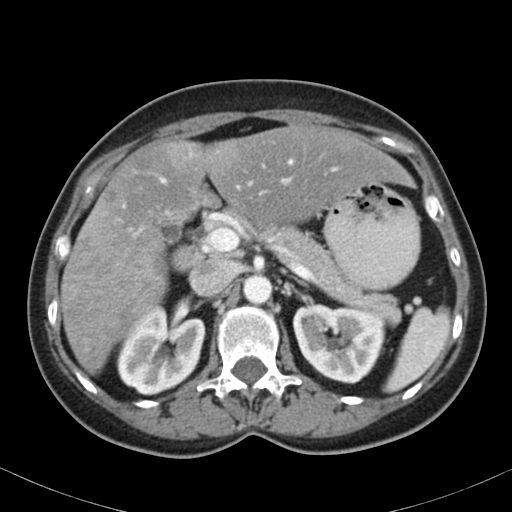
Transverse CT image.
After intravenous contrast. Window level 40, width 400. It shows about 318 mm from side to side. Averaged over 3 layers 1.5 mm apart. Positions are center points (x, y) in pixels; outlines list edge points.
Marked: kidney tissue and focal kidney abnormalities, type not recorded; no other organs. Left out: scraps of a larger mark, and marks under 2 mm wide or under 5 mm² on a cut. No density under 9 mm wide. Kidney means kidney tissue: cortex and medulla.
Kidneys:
Right kidney tissue: outline (158, 309) (164, 310) (166, 314) (166, 329) (168, 333) (176, 329) (185, 321) (198, 319) (201, 320) (205, 325) (205, 336) (202, 343) (198, 364) (188, 377) (165, 391) (156, 394) (141, 394) (134, 386) (127, 385) (120, 377) (118, 368) (119, 353) (124, 343) (138, 324) (147, 316). Left kidney tissue: outline (317, 305) (325, 306) (332, 310) (350, 308) (354, 310) (363, 311) (369, 314) (373, 314) (382, 319) (384, 323) (384, 340) (381, 349) (372, 367) (356, 384) (348, 384) (325, 375) (309, 363) (304, 356) (298, 340) (296, 338) (293, 320) (299, 308) (303, 306).
No lesion is recorded in either kidney on this cut.